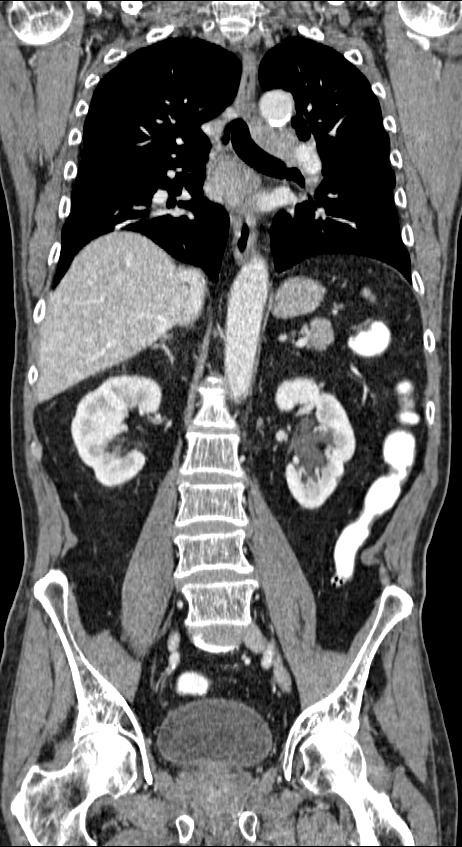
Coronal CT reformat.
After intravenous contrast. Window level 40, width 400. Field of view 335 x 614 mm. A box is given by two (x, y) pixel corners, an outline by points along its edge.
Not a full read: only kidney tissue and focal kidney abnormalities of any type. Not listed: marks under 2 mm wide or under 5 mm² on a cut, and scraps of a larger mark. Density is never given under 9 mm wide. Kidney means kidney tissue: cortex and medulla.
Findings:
Right kidney tissue: outline (117, 377) (131, 377) (133, 379) (151, 379) (160, 388) (161, 402) (160, 407) (153, 414) (145, 410) (140, 410) (138, 408) (130, 408) (125, 416) (122, 418) (119, 432) (110, 441) (111, 449) (113, 451) (115, 449) (123, 453) (137, 451) (143, 454) (145, 463) (132, 480) (128, 480) (124, 484) (108, 486) (102, 484) (97, 480) (95, 471) (88, 464) (85, 463) (76, 447) (70, 430) (71, 424) (77, 415) (78, 406) (82, 400) (92, 391) (95, 391) (101, 387) (108, 379) (115, 379). Left kidney tissue: outline (291, 379) (311, 379) (322, 391) (329, 395) (332, 395) (338, 400) (346, 413) (347, 419) (350, 422) (350, 425) (353, 429) (354, 437) (356, 439) (356, 449) (350, 460) (344, 465) (343, 475) (340, 478) (335, 490) (318, 509) (304, 509) (292, 495) (291, 490) (288, 486) (287, 466) (288, 464) (295, 466) (300, 477) (304, 480) (306, 478) (315, 478) (320, 472) (319, 471) (322, 464) (325, 464) (329, 459) (331, 454) (330, 450) (332, 448) (331, 440) (325, 427) (318, 422) (317, 409) (313, 404) (303, 404) (301, 406) (297, 406) (290, 412) (281, 412) (280, 409) (277, 407) (275, 403) (277, 389) (282, 383) (285, 381) (289, 381).
No lesion is recorded in either kidney on this cut.